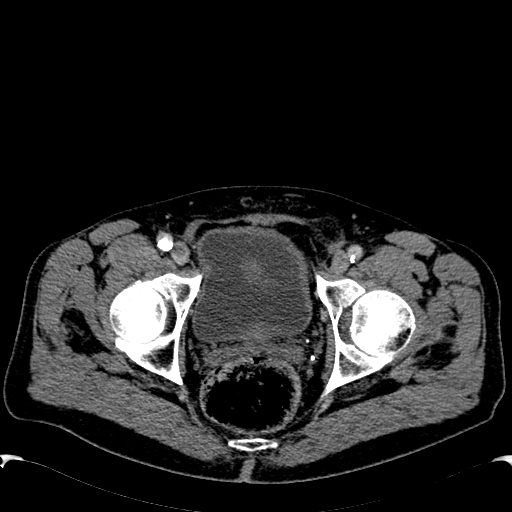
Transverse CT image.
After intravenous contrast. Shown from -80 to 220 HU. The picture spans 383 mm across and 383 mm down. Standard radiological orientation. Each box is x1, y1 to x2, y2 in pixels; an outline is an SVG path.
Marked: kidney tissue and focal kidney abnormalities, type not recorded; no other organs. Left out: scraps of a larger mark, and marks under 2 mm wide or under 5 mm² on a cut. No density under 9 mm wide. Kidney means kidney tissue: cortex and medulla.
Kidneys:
The slice lies below the level of the kidneys, by about 17 cm; no kidney tissue is cut.